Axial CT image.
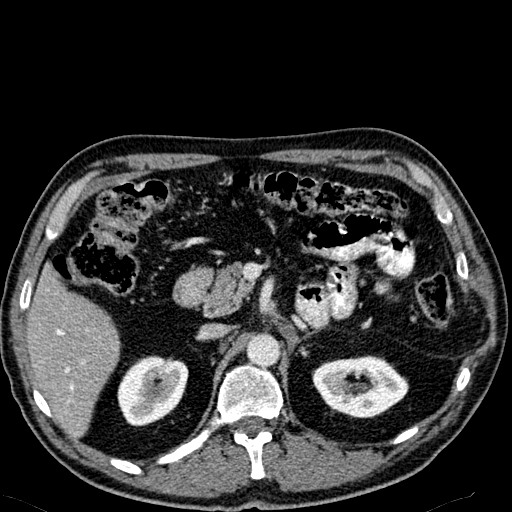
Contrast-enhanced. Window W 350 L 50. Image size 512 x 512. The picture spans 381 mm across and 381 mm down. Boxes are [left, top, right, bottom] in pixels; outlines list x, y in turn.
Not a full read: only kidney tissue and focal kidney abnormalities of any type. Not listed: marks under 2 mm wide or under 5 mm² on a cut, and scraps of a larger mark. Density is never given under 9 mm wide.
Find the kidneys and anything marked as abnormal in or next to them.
Right kidney tissue: outline [149, 357, 160, 357, 165, 361, 180, 361, 187, 367, 188, 380, 185, 386, 184, 394, 181, 397, 179, 403, 169, 413, 164, 415, 157, 421, 143, 423, 142, 425, 136, 426, 126, 421, 124, 412, 121, 409, 118, 392, 120, 391, 122, 380, 124, 379, 125, 375, 128, 373, 130, 368, 135, 366, 141, 360, 148, 359], at the level of its upper pole. Left kidney tissue: outline [367, 356, 382, 359, 386, 361, 388, 364, 390, 364, 407, 383, 406, 395, 394, 406, 389, 407, 386, 411, 378, 415, 375, 415, 374, 417, 352, 417, 351, 415, 341, 413, 340, 411, 332, 409, 325, 402, 323, 397, 314, 386, 314, 371, 317, 368, 323, 366, 324, 364, 330, 363, 331, 361, 359, 359, 360, 357], at the level of its upper pole.
- The left kidney has a focal lesion of 0.8 x 0.8 cm, posterior part, at [362, 399, 375, 411].
No focal abnormality is marked in the right kidney on this image.